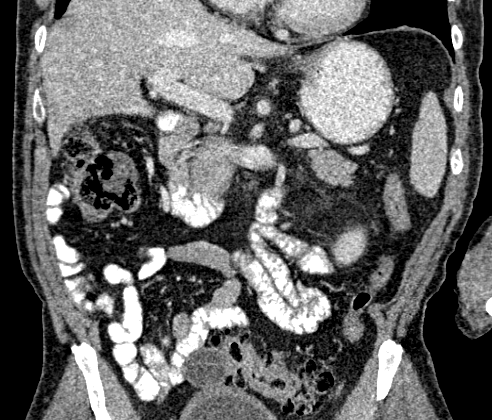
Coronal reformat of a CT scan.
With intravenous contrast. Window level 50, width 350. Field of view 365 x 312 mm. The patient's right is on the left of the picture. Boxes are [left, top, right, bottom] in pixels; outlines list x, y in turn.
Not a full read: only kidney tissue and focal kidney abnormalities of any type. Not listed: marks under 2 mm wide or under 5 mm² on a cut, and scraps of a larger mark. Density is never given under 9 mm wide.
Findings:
No right kidney on this image. Left kidney tissue: [332, 230, 366, 267].
The left kidney shows no marked focal lesion here.